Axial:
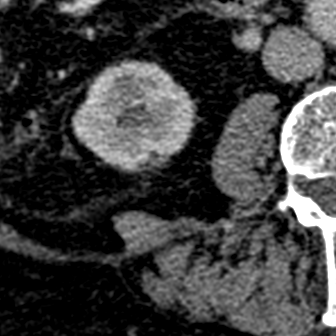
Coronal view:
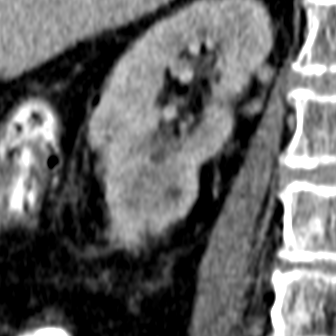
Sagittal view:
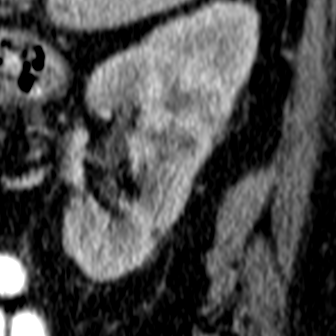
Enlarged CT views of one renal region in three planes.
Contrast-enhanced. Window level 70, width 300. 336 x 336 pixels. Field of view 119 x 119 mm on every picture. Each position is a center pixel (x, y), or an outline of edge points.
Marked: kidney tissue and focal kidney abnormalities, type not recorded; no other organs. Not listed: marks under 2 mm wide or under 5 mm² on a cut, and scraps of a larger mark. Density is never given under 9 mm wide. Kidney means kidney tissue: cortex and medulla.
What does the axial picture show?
Right kidney tissue: outline (122, 60) (147, 60) (149, 64) (157, 65) (163, 71) (168, 72) (173, 81) (189, 95) (193, 103) (193, 125) (191, 127) (189, 138) (184, 141) (184, 146) (170, 159) (164, 155) (154, 151) (148, 159) (139, 163) (136, 171) (126, 171) (122, 169) (119, 164) (114, 164) (110, 160) (104, 160) (99, 157) (95, 151) (91, 150) (87, 146) (87, 143) (84, 140) (78, 137) (78, 132) (73, 127) (73, 120) (78, 115) (78, 108) (85, 103) (92, 81) (95, 80) (101, 72) (106, 71) (114, 65) (120, 64), at the level of its lower pole.
The right kidney has an abnormality of 1.2 x 0.8 cm, posterior part, at center (153, 161).
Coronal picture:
Right kidney tissue: outline (194, 0) (258, 0) (264, 6) (269, 15) (268, 29) (273, 35) (273, 45) (263, 66) (247, 83) (231, 106) (227, 125) (226, 143) (211, 164) (198, 175) (201, 178) (200, 185) (196, 191) (193, 204) (188, 213) (173, 227) (163, 230) (146, 228) (140, 234) (143, 243) (141, 247) (138, 249) (127, 249) (122, 246) (114, 232) (100, 166) (100, 155) (92, 143) (93, 111) (100, 99) (112, 69) (135, 40) (155, 22) (170, 13) (176, 12) (183, 5) (191, 3).
Abnormality of the right kidney, lower pole, 1.1 x 0.5 cm, at center (155, 234).
Right renal abnormality, at center (172, 195); smaller than 5 mm in this plane.
0.5 x 0.5 cm abnormality of the right kidney, medial upper pole, at center (274, 26).
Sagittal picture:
Right kidney tissue: outline (217, 0) (241, 0) (244, 3) (251, 4) (255, 8) (259, 18) (259, 40) (257, 55) (253, 61) (252, 67) (234, 100) (232, 109) (223, 126) (211, 143) (202, 169) (192, 180) (193, 190) (191, 197) (186, 202) (180, 218) (170, 228) (155, 228) (153, 230) (152, 234) (159, 243) (148, 264) (143, 266) (136, 273) (127, 275) (119, 282) (92, 282) (69, 256) (65, 242) (65, 217) (67, 208) (74, 203) (95, 202) (105, 207) (111, 214) (115, 214) (118, 209) (119, 199) (132, 198) (137, 192) (143, 149) (142, 128) (138, 110) (134, 107) (128, 112) (122, 109) (116, 109) (111, 113) (101, 114) (91, 100) (88, 83) (98, 67) (118, 51) (123, 50) (128, 46) (135, 45) (141, 38) (146, 37) (152, 30) (159, 28) (164, 22) (172, 20) (185, 13) (193, 12) (202, 5) (213, 3).
- Abnormality of the right kidney, posterior lower pole, 0.8 x 0.5 cm, at center (162, 234).
- Abnormality of the right kidney, at center (188, 143); seen only at its margin on this cut.
- Right renal abnormality, at center (207, 119); seen only at its margin on this cut.
Axial center (153, 161), coronal center (155, 234) and sagittal center (162, 234) show the same abnormality: right kidney, posterior lower pole, 12 x 7 x 5 mm (transverse x AP x craniocaudal).